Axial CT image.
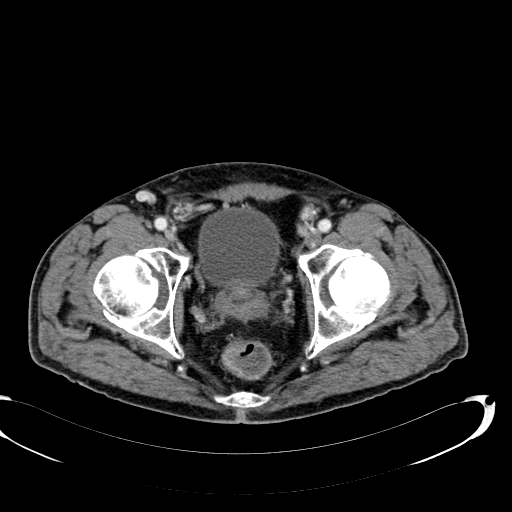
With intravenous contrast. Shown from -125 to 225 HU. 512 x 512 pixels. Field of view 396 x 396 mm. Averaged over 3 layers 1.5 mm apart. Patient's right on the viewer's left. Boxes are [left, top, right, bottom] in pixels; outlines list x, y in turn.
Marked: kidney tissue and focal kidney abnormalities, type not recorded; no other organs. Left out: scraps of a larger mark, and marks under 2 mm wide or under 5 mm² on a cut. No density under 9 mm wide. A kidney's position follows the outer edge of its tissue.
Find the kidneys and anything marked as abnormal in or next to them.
The slice lies below the level of the kidney, by roughly 16 cm; no kidney tissue is cut.